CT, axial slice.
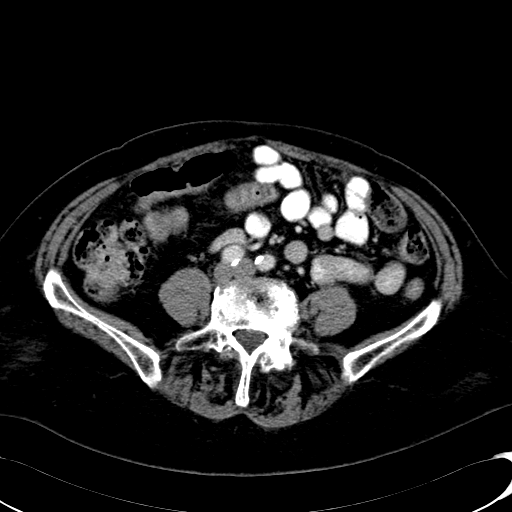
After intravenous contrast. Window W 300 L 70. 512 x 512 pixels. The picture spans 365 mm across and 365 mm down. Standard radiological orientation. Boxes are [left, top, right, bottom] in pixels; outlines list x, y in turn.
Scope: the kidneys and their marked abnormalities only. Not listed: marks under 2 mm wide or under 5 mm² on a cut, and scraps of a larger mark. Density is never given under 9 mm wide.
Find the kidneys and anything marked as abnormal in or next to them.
The slice lies below the level of the kidneys, by less than 3 cm; no kidney tissue is cut.